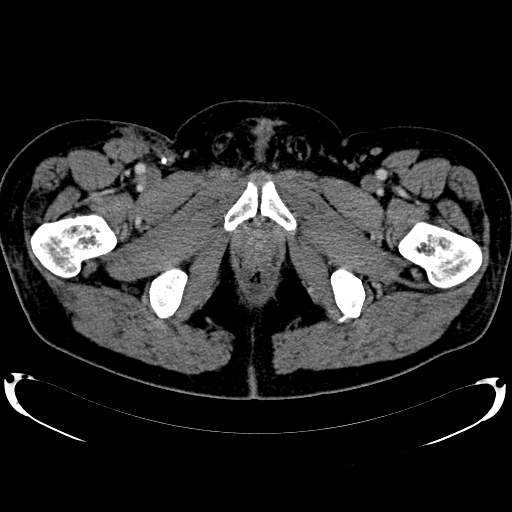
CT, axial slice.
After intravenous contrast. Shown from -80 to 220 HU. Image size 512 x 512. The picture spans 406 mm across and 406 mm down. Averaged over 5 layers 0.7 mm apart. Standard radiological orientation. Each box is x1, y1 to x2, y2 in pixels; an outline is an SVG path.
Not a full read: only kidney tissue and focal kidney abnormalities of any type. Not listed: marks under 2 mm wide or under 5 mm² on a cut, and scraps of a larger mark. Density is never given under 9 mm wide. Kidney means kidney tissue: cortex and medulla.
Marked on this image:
No kidney is on this slice, which lies roughly 22 cm below the level of the kidneys.